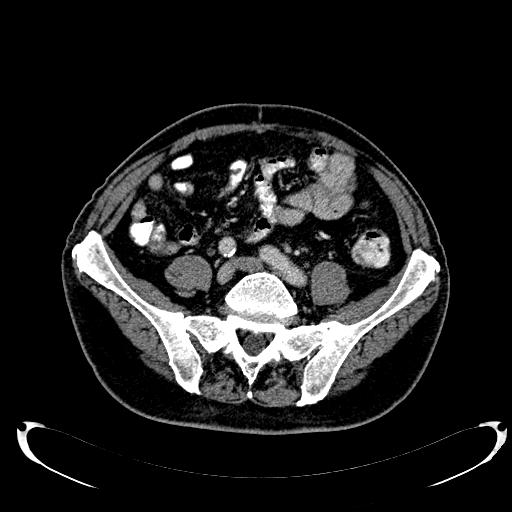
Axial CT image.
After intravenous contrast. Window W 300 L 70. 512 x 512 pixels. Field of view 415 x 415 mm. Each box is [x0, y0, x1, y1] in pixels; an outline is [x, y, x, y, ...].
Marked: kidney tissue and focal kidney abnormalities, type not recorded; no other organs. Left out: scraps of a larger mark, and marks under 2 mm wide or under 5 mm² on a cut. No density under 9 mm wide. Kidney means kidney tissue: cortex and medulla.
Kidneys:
This slice is roughly 5 cm below the level of the kidneys and shows no kidney.